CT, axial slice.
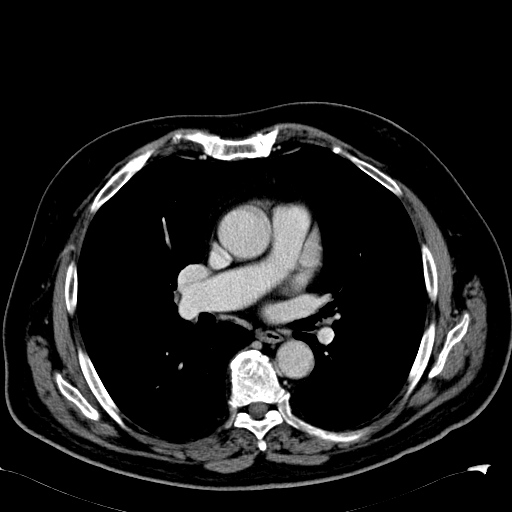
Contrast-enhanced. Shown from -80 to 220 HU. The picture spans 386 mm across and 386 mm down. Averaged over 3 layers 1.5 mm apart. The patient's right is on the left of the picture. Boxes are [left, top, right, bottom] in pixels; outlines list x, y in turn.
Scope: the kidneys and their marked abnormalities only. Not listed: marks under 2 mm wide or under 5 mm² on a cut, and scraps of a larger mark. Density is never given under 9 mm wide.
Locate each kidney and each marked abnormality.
The slice lies above the level of the kidney, by roughly 17 cm; no kidney tissue is cut.